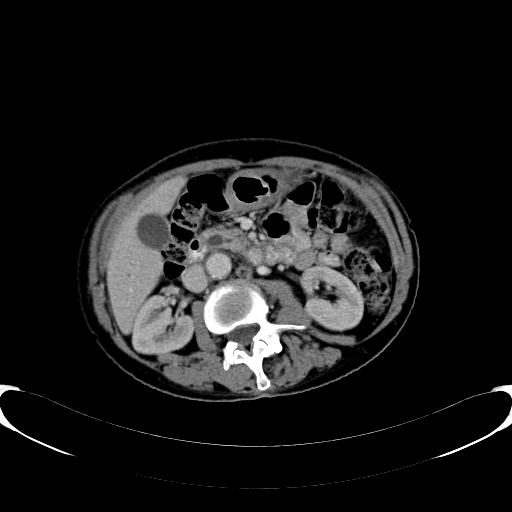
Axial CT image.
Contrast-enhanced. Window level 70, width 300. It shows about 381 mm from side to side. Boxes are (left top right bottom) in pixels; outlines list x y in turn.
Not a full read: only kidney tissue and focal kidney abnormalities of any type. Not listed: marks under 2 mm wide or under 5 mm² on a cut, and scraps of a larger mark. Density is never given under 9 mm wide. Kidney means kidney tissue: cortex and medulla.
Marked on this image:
Right kidney tissue: (130 294 196 357), at the level of its interpolar region. The left renal parenchyma is at (300 265 366 333).
No focal abnormality is marked in either kidney on this image.